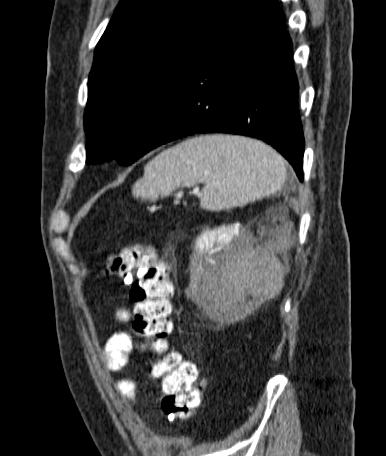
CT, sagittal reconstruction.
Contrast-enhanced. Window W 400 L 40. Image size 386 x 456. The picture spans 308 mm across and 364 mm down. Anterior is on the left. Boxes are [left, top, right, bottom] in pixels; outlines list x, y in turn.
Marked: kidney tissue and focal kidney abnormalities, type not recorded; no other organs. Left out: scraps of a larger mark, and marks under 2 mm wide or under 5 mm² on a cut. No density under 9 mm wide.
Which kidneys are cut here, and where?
Left kidney tissue: in two parts, outline [221, 225, 241, 225, 247, 229, 248, 233, 239, 233, 237, 237, 233, 237, 232, 238, 233, 240, 230, 243, 230, 246, 227, 248, 218, 248, 216, 246, 213, 246, 208, 250, 203, 250, 194, 255, 195, 243, 201, 233, 203, 231, 208, 231, 210, 229, 214, 229, 216, 227, 219, 227] and [257, 216, 278, 229].
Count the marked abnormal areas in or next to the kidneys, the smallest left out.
One.
Lesion of the left kidney, 116 x 72 mm, outline [284, 203, 297, 203, 296, 206, 291, 207, 288, 210, 288, 215, 293, 224, 293, 230, 295, 231, 295, 242, 292, 246, 289, 247, 286, 253, 286, 257, 282, 257, 280, 258, 283, 259, 283, 262, 286, 265, 285, 267, 288, 271, 284, 279, 283, 285, 277, 295, 275, 297, 263, 301, 261, 303, 261, 306, 252, 306, 252, 311, 244, 312, 243, 313, 245, 315, 241, 316, 241, 319, 238, 319, 235, 323, 219, 323, 217, 321, 209, 319, 206, 315, 207, 313, 201, 310, 198, 304, 191, 296, 190, 278, 192, 257, 202, 250, 207, 250, 211, 246, 218, 246, 220, 248, 225, 248, 229, 246, 230, 242, 233, 239, 232, 237, 238, 236, 238, 233, 259, 233, 261, 231, 261, 227, 270, 227, 274, 225, 276, 223, 273, 221, 273, 218, 262, 217, 269, 207, 275, 205, 282, 205]; mean about 45 HU, hypodense to the adjacent parenchyma (125 HU).